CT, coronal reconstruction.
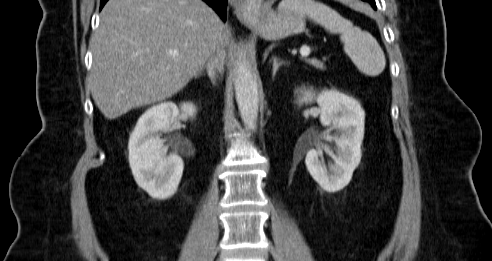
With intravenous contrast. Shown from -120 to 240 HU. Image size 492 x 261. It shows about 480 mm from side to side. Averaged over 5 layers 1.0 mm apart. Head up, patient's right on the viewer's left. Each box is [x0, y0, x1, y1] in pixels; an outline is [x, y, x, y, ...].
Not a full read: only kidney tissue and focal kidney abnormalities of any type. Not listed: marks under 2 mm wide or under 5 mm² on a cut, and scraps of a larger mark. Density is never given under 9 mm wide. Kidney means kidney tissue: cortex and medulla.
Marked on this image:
Right kidney [126, 101, 197, 201]. Left kidney [299, 88, 366, 194].
No abnormality is recorded in either kidney on this cut.